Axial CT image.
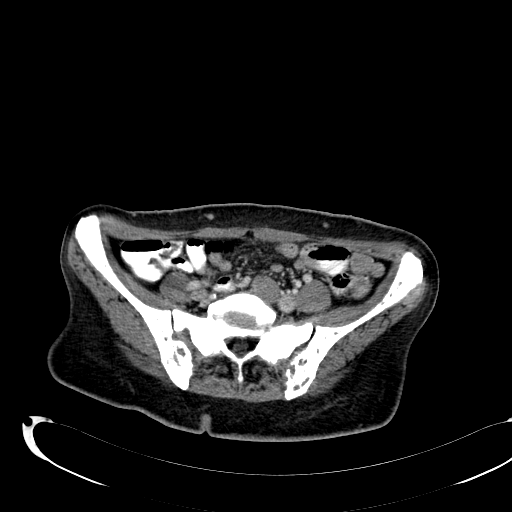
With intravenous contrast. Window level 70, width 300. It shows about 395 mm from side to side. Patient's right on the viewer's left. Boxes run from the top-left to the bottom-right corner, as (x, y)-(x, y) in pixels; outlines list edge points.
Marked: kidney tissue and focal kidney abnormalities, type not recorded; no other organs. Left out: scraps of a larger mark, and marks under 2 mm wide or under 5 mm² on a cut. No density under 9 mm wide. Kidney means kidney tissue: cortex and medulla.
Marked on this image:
This slice is about 4 cm below the level of the kidneys and shows no kidney.